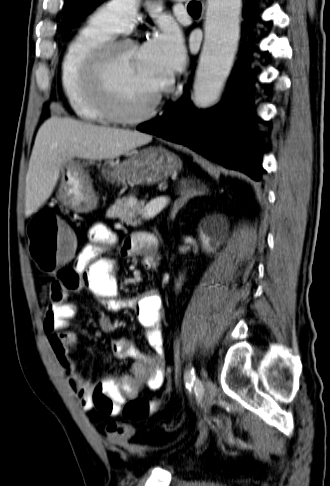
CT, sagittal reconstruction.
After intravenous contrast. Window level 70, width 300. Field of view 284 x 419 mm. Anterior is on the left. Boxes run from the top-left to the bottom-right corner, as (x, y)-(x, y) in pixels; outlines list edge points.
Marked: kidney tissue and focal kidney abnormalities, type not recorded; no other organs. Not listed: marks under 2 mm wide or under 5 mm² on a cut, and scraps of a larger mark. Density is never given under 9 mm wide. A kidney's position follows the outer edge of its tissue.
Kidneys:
Left kidney tissue: outline (201, 231) (209, 239) (209, 243) (212, 246) (214, 246) (217, 242) (223, 241) (223, 244) (217, 254) (208, 255) (200, 247) (199, 242) (199, 232).
- 30 x 25 mm focal lesion of the left kidney, at (198, 211)-(229, 248); average density 0 HU, close to water in density, lower than the kidney tissue beside it (about 35 HU).